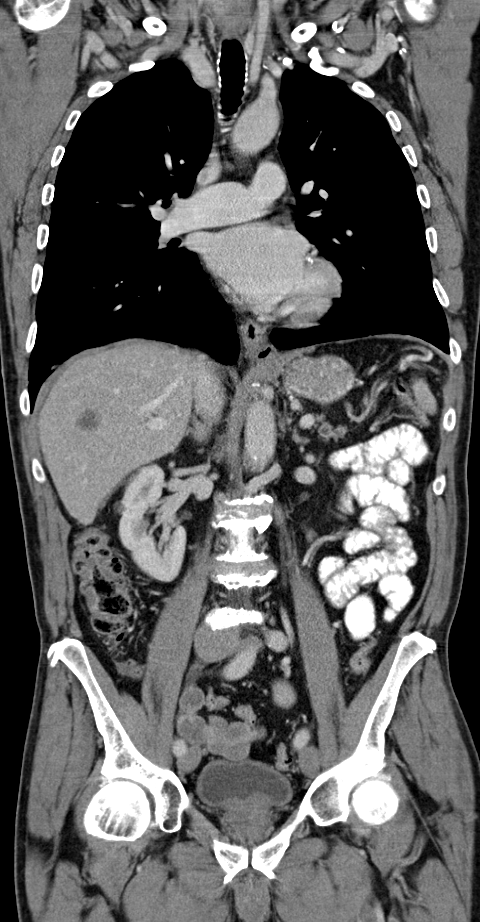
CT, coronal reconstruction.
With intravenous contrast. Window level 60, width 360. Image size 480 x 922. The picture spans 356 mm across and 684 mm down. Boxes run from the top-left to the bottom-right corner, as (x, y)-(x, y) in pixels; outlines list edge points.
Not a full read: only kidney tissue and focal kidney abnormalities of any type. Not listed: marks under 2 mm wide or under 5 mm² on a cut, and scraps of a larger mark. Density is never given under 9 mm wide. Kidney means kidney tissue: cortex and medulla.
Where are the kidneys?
The right renal parenchyma is at (118, 464)-(189, 584). The left kidney is not seen on this cut.
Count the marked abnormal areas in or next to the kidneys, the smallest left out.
One.
- The right kidney has an abnormality of 0.9 x 0.6 cm, lateral mid portion, at (114, 500)-(125, 514).